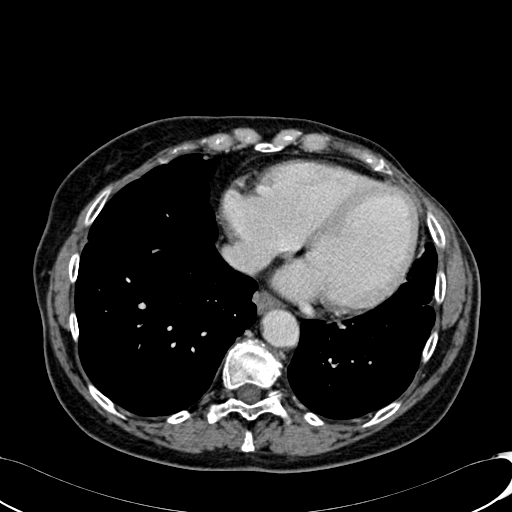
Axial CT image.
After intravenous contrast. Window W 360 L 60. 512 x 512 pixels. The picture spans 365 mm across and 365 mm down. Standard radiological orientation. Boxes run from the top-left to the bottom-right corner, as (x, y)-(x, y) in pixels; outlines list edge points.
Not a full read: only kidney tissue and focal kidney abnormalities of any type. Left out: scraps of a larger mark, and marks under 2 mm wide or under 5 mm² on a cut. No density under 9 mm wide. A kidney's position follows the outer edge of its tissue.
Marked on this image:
This slice is about 5 cm above the level of the kidneys and shows no kidney.